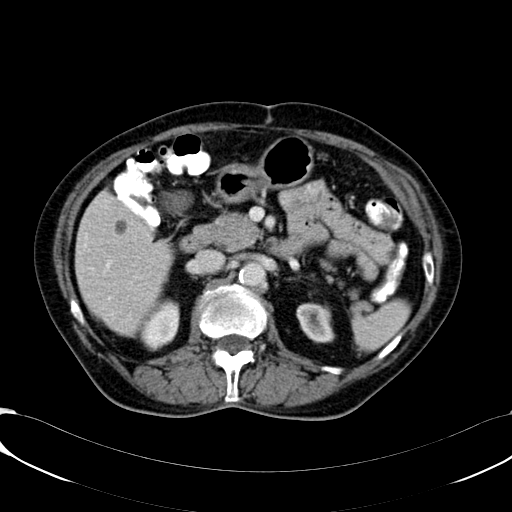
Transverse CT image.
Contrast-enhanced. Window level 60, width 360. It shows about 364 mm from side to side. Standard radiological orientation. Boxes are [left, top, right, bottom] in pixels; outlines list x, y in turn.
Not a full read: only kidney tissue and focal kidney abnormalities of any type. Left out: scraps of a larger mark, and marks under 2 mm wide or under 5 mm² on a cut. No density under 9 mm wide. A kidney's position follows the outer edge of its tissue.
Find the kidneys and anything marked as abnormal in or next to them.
The right renal parenchyma is at [142, 302, 181, 352], at the level of its upper pole. Left kidney [294, 302, 335, 344], at the level of its upper pole.
No focal abnormality is recorded in either kidney on this cut.